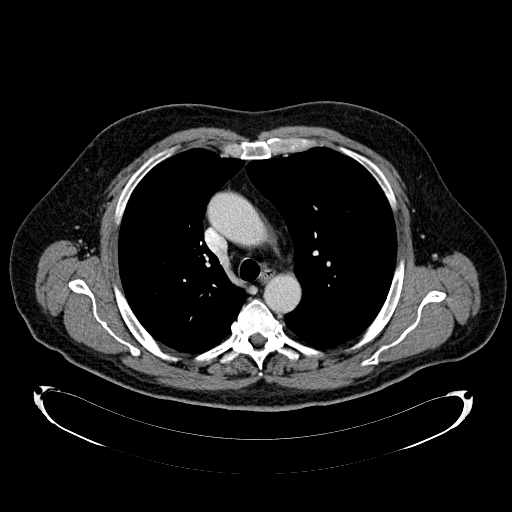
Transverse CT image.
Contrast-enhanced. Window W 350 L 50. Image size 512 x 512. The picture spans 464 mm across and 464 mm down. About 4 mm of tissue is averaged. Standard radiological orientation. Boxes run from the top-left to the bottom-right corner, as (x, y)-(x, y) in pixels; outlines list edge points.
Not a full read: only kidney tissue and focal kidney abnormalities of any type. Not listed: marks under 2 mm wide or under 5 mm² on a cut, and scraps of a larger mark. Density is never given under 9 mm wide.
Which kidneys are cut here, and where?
No kidney is on this slice, which lies about 19 cm above the level of the kidneys.
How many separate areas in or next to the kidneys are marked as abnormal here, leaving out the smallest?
None.